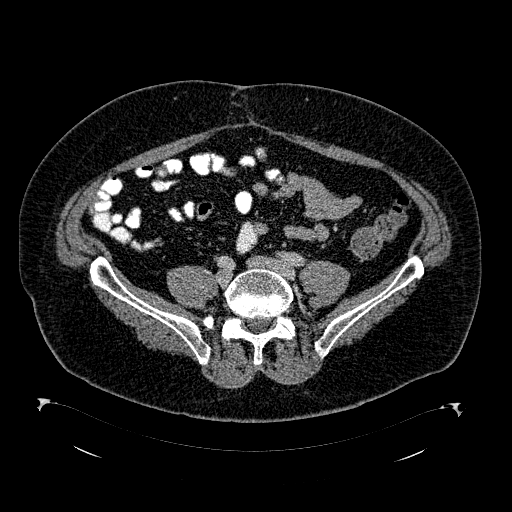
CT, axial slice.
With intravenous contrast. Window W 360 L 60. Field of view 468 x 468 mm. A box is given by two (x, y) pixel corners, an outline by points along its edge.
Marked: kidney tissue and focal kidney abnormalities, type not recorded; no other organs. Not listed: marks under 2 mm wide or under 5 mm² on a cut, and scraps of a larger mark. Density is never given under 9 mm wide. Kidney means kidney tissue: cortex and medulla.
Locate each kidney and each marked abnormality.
The slice lies below the level of the kidneys, by roughly 8 cm; no kidney tissue is cut.